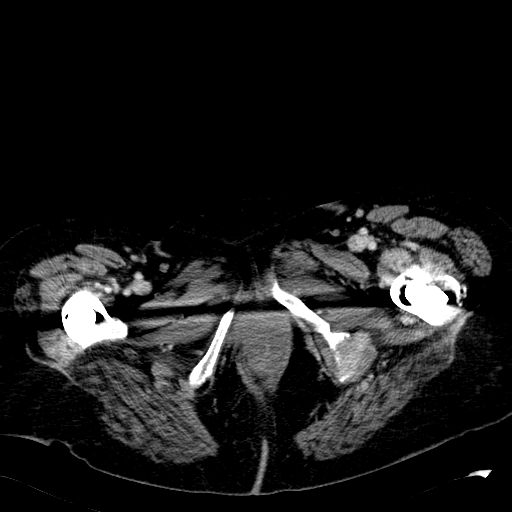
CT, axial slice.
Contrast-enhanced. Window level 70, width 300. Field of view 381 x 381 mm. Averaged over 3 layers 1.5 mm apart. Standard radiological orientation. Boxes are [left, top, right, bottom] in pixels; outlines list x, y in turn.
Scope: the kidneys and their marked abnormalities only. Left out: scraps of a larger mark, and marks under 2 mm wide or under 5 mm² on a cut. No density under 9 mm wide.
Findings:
No kidney is on this slice, which lies roughly 19 cm below the level of the kidneys.